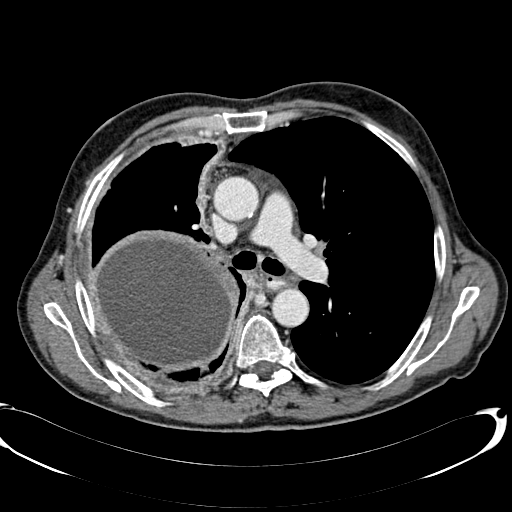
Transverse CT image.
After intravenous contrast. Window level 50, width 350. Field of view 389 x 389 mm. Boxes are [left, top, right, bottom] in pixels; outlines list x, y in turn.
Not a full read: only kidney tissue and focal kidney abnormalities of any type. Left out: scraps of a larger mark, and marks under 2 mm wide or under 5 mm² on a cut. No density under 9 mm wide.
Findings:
This slice is about 16 cm above the level of the kidney and shows no kidney.